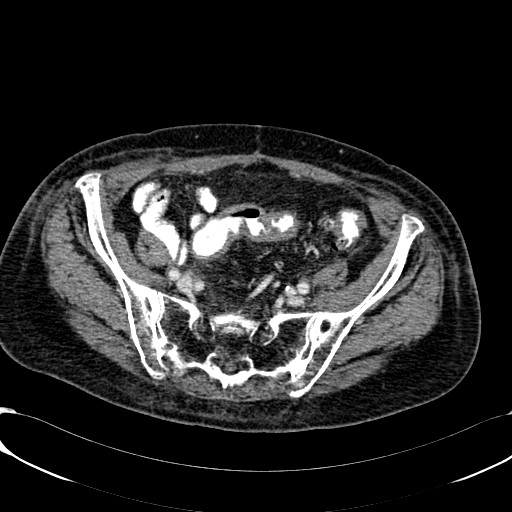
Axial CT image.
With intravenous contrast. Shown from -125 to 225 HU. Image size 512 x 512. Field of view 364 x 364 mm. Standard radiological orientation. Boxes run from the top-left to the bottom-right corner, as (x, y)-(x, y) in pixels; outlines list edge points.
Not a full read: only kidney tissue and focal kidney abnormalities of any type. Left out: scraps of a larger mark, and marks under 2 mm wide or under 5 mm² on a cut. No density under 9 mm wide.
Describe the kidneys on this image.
No kidney is on this slice, which lies about 7 cm below the level of the kidneys.